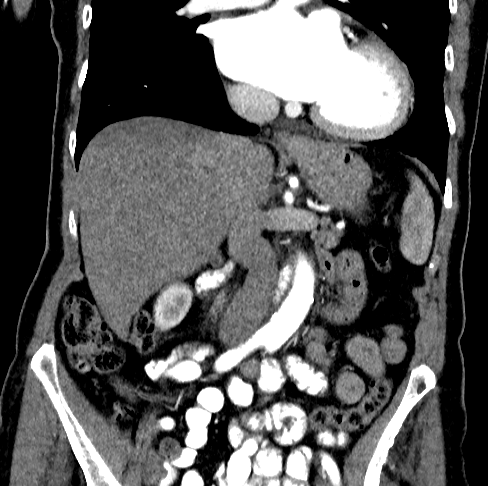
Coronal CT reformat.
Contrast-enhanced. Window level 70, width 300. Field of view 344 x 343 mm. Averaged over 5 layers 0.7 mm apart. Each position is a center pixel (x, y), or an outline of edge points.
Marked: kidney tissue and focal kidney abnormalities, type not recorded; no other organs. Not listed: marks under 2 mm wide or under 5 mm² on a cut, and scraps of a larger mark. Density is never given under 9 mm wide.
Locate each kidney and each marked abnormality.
Right kidney tissue: outline (177, 284) (184, 284) (191, 289) (192, 300) (190, 307) (178, 325) (173, 326) (169, 329) (162, 329) (155, 323) (157, 318) (155, 311) (157, 298) (163, 289) (171, 285). The left kidney is not seen on this cut.
The right kidney shows no marked abnormality here.